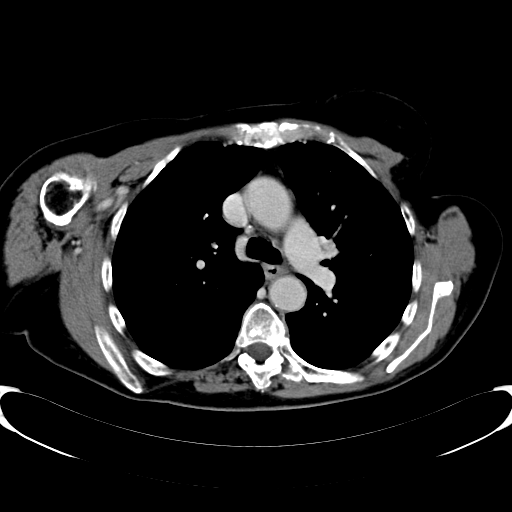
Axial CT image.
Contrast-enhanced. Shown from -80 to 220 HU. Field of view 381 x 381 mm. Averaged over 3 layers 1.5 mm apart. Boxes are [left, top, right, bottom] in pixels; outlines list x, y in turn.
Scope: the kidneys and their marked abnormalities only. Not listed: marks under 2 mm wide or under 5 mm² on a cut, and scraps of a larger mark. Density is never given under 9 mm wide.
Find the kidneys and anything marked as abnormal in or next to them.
This slice is roughly 12 cm above the level of the kidneys and shows no kidney.